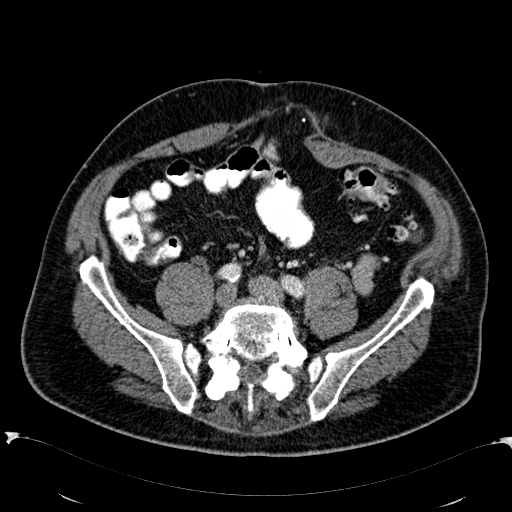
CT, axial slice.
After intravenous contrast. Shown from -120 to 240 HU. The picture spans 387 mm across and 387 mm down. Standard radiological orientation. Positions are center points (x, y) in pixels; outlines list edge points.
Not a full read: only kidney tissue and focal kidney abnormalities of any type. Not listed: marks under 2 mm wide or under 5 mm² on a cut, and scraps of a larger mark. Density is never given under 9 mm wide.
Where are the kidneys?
The slice lies below the level of the kidneys, by roughly 7 cm; no kidney tissue is cut.
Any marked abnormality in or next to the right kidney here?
No.
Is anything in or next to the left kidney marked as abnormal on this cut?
No.